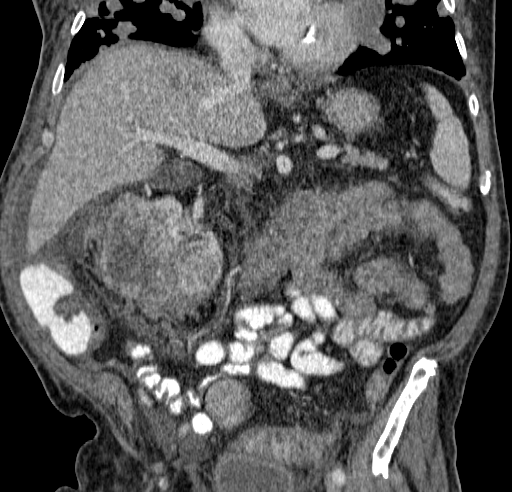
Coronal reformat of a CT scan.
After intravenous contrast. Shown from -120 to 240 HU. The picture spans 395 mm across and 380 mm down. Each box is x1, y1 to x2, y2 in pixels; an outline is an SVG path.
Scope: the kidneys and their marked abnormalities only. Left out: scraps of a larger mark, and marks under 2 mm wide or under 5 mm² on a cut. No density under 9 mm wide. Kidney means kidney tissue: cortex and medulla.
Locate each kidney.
Right kidney tissue: outline M166 196L174 198L182 206L184 214L186 216L192 218L208 228L205 231L206 233H214L216 235L222 251V258L220 254L213 247H210L203 243H197L199 239L202 238L201 237H199L201 235L200 234L193 233L191 231H184L181 233L183 235L178 236L175 233L177 227L171 222L169 214L166 212H158L141 199L145 198L147 200H156L158 198H164Z. No left kidney on this image.
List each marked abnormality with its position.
113 x 91 mm focal lesion of the right kidney, outline M119 194H134L140 200L149 204L156 210L160 212H168L170 214V219L178 226L176 233L179 237L175 240L176 241H181L183 243H204L206 245L215 247L219 251L222 259V264L219 266V269L221 271L218 276L220 281L217 283L218 287L216 292L214 294H211L208 298H206L205 299L207 301L201 303L196 307L195 312L198 317H186L184 319H178L176 321L171 319H163L161 317H156L154 319H139L137 323H133L131 321L126 319H130V317L117 315L120 312L121 310L114 309L112 306L120 305L121 303L113 292L101 289L102 283L98 280L93 272V265L96 263L93 262L95 259L92 255L98 250L99 246L93 241H84L85 237L82 235L87 231L83 229L93 223L101 222H94L92 216L96 212H104L106 210L105 207L111 202H113L116 199L117 195Z; about 50 HU inside, hypodense to the adjacent parenchyma (85 HU).
The right kidney has a focal lesion of 21 x 5 mm, at x1=150 y1=322 x2=179 y2=330; on this cut it lies apart from the kidney tissue, which it reaches on other slices.